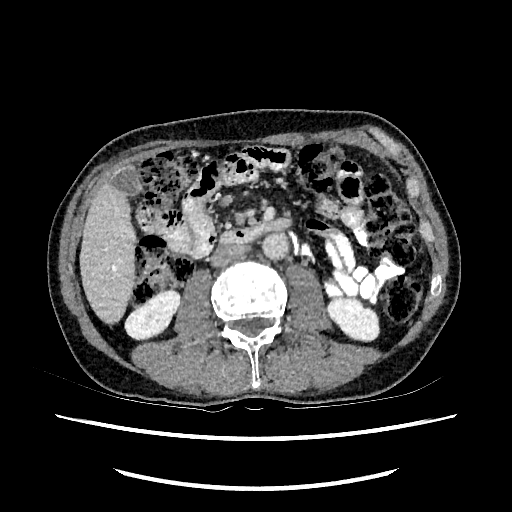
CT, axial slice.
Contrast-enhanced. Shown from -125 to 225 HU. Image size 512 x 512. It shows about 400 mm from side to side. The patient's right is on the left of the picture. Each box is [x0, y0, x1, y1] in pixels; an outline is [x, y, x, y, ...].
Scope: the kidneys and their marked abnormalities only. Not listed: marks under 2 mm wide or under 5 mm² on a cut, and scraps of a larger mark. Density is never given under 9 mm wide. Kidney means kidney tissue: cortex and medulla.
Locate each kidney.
The right renal parenchyma is at [123, 290, 182, 341], cut through its lower pole. Left kidney tissue: [327, 297, 382, 343], at the level of its lower pole.
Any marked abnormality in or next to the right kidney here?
No. The right kidney shows no marked abnormality here.
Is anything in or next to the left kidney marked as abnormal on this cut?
No. The left kidney shows no marked abnormality here.